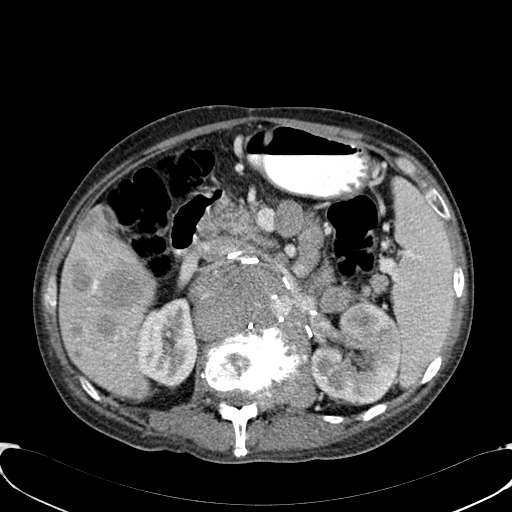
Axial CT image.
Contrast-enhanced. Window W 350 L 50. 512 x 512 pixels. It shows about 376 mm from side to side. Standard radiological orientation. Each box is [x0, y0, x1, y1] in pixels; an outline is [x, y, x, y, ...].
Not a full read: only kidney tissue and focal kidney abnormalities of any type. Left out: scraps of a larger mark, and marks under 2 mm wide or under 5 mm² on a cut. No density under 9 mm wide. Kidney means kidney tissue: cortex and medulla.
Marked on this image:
The right renal parenchyma is at [137, 298, 199, 386]. Left kidney [310, 303, 402, 406], cut through its middle third.
No focal abnormality is marked in either kidney on this image.